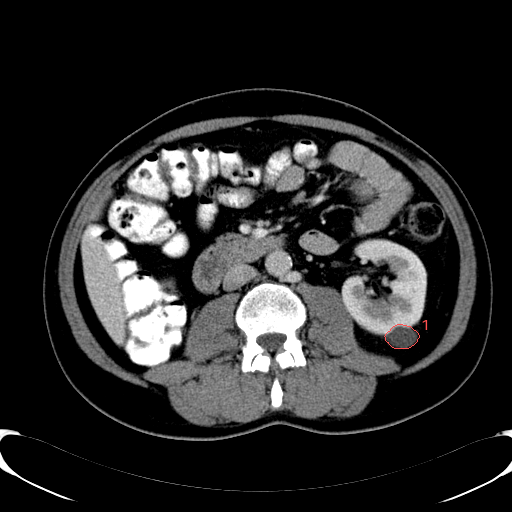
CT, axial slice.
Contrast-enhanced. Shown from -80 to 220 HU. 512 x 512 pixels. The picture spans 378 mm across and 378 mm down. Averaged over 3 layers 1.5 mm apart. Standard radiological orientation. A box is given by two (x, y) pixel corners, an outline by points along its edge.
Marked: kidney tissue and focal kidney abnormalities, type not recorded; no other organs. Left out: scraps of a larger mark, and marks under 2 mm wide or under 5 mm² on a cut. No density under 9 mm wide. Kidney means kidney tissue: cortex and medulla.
There is no right kidney. Left kidney tissue: outline (368, 240) (387, 240) (396, 242) (397, 244) (408, 248) (410, 251) (412, 251) (415, 255) (419, 257) (424, 265) (425, 270) (427, 271) (427, 294) (425, 295) (423, 315) (419, 322) (412, 326) (411, 328) (398, 326) (394, 328) (386, 336) (378, 335) (377, 333) (371, 332) (370, 330) (363, 328) (361, 325) (358, 324) (352, 317) (352, 315) (349, 313) (348, 308) (345, 306) (342, 297) (342, 287) (345, 280) (350, 278) (351, 276) (362, 276) (363, 278) (367, 278) (366, 286) (368, 289) (368, 294) (373, 299) (387, 296) (391, 290) (390, 283) (396, 279) (396, 275) (391, 270) (388, 264) (374, 262) (368, 259) (359, 259) (355, 255) (355, 248) (362, 242), cut through its middle third.
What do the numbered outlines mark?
1. The left kidney has a focal abnormality of 23 by 15 mm, posterior part, about 20 HU inside, close to water in density.